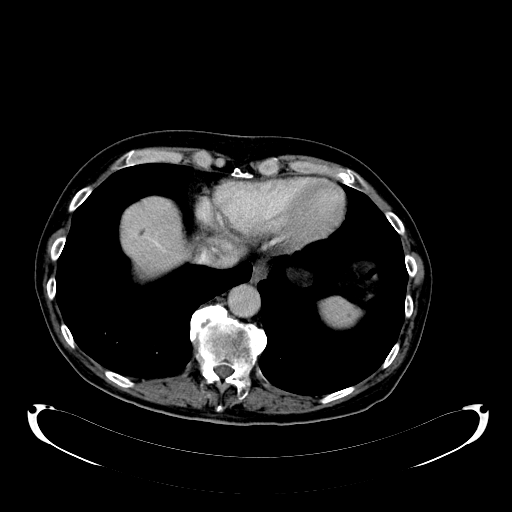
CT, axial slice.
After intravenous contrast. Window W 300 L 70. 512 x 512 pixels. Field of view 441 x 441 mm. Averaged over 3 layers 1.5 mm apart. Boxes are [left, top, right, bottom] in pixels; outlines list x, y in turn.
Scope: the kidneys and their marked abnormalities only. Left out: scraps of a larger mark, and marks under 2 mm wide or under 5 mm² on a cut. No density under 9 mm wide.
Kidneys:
The slice lies above the level of the kidneys, by roughly 3 cm; no kidney tissue is cut.